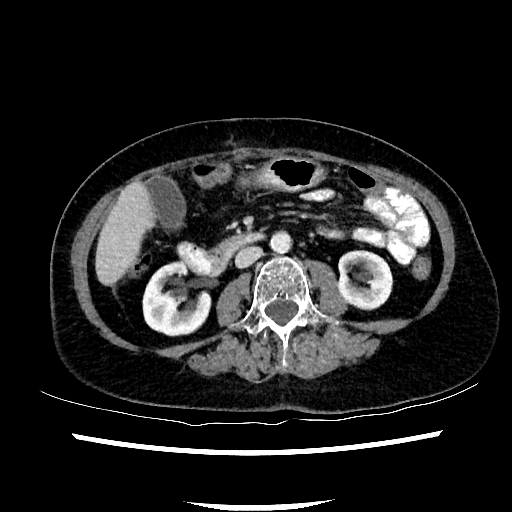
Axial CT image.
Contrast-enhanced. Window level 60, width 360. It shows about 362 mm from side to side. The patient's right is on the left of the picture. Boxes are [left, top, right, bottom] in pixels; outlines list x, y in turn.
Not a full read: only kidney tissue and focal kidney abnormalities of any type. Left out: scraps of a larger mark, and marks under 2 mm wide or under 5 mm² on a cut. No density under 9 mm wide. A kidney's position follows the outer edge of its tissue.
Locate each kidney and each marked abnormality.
The right renal parenchyma is at [140, 261, 212, 337]. The left renal parenchyma is at [336, 249, 394, 310].
No focal abnormality is marked in either kidney on this image.